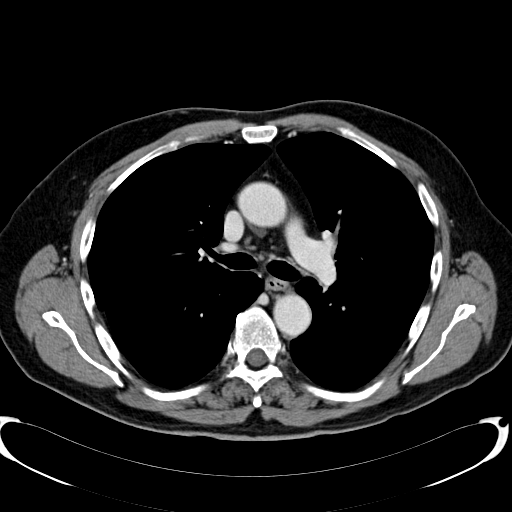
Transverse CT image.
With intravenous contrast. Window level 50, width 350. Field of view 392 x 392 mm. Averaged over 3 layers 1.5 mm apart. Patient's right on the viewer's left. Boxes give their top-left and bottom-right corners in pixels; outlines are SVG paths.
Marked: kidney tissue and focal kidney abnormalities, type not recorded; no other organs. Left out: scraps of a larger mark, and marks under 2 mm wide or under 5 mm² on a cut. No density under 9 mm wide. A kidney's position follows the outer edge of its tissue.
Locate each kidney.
This slice is roughly 17 cm above the level of the kidneys and shows no kidney.
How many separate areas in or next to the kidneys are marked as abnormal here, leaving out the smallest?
None.